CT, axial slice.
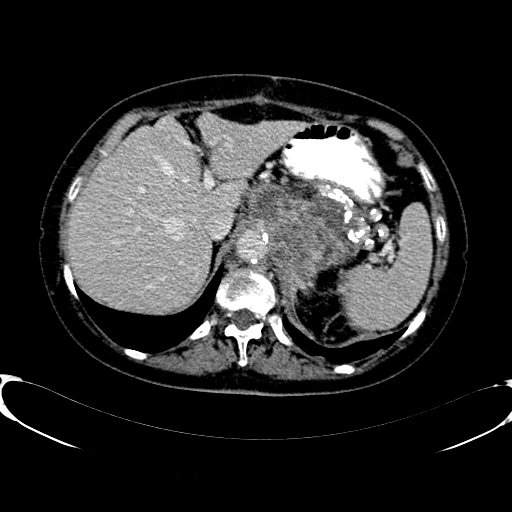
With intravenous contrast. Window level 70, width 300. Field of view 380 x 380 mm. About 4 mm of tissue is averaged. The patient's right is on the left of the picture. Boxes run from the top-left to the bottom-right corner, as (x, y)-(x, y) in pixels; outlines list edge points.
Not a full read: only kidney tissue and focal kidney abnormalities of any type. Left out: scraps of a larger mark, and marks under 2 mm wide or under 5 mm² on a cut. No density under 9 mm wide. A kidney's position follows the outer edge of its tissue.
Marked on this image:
The slice lies above the level of the kidney, by about 4 cm; no kidney tissue is cut.